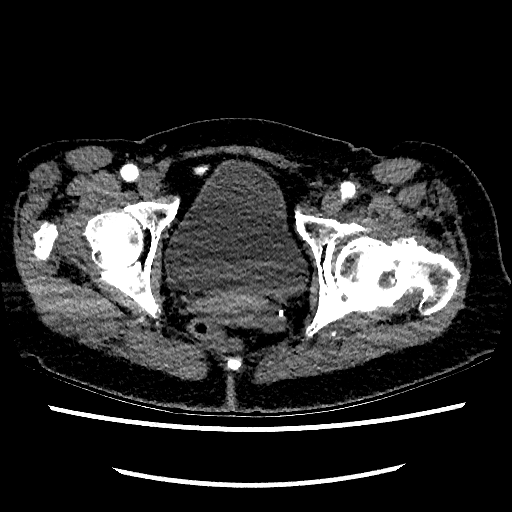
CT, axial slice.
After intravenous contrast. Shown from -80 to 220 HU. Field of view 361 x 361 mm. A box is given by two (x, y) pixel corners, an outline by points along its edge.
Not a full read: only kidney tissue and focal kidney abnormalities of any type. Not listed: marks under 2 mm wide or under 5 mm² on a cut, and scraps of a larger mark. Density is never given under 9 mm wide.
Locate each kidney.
This slice is roughly 14 cm below the level of the kidneys and shows no kidney.
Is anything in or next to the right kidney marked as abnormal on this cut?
No.
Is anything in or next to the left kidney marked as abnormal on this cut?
No.